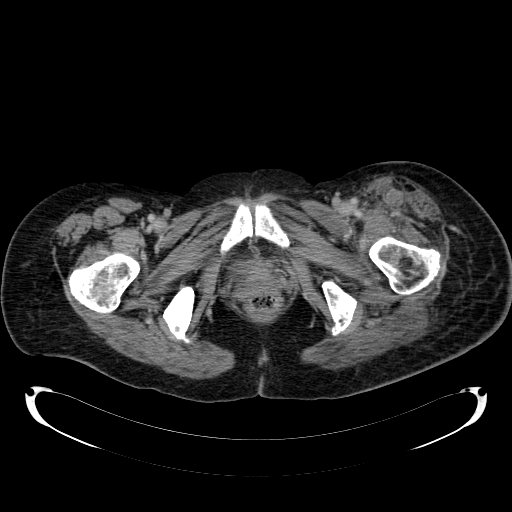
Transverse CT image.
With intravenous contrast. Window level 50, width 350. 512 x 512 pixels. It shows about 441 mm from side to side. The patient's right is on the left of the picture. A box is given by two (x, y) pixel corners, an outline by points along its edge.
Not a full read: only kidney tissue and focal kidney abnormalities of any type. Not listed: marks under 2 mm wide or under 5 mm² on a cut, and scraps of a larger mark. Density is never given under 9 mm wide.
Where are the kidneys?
No kidney is on this slice, which lies roughly 15 cm below the level of the kidneys.
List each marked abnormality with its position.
None.